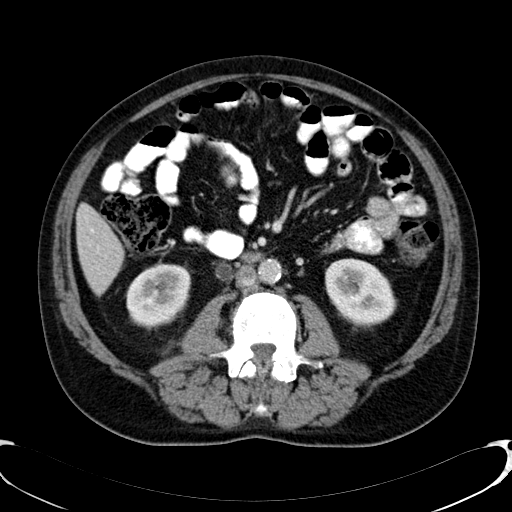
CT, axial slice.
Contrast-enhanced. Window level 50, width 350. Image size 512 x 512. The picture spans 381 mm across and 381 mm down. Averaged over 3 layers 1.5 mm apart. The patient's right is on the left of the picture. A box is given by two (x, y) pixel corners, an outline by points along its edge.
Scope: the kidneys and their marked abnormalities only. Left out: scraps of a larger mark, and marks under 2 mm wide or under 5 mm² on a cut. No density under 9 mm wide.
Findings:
Right kidney (124, 263)-(193, 329), at the level of its lower third. The left renal parenchyma is at (323, 256)-(398, 327), cut through its lower third.
No lesion is recorded in either kidney on this cut.